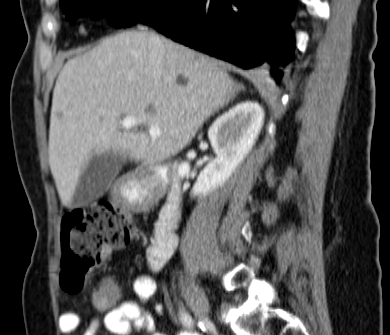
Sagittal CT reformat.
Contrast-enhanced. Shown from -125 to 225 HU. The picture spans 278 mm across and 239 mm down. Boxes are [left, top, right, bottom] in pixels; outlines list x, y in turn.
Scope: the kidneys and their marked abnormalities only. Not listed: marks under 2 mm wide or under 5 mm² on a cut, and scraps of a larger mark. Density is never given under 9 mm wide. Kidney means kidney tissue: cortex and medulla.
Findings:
Right kidney tissue: outline [244, 101, 257, 101, 264, 112, 264, 121, 253, 146, 234, 173, 221, 187, 204, 194, 195, 194, 194, 188, 199, 175, 209, 160, 215, 156, 209, 140, 209, 128, 223, 114, 225, 114, 229, 110].